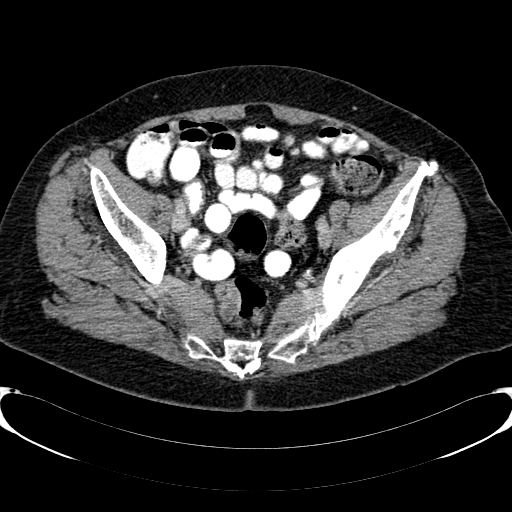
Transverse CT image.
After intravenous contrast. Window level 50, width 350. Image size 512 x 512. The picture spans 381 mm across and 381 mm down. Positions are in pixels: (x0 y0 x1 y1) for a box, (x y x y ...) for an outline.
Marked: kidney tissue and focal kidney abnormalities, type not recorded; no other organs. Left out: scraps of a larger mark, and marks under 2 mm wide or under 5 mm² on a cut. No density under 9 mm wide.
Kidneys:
This slice is about 8 cm below the level of the kidneys and shows no kidney.